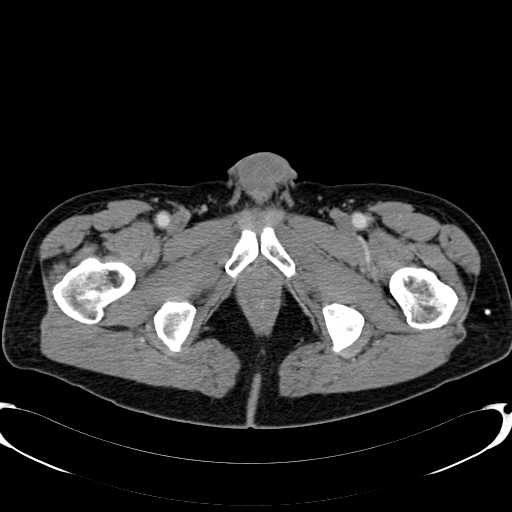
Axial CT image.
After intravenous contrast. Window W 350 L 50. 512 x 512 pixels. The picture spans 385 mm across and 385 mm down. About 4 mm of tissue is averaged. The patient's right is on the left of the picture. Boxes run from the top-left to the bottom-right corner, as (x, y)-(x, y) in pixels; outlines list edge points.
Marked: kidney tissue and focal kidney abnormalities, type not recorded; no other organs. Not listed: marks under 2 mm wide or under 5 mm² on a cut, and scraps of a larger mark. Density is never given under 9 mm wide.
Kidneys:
No kidney is on this slice, which lies about 20 cm below the level of the kidneys.